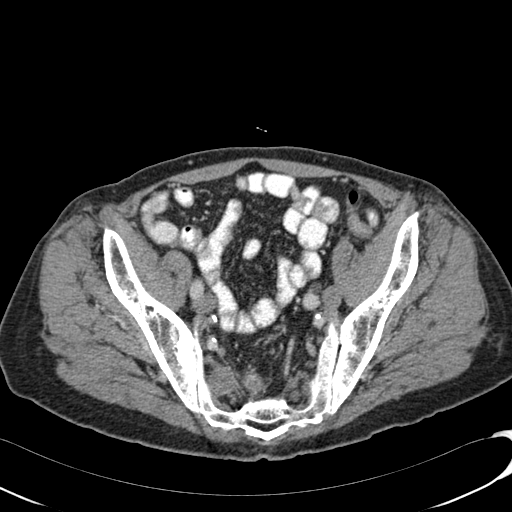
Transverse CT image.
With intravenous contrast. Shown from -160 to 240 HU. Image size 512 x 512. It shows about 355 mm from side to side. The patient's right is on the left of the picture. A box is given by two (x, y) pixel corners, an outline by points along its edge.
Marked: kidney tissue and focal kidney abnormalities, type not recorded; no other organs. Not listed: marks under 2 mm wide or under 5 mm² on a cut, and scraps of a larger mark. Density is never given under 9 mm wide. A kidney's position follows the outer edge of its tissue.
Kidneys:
This slice is about 10 cm below the level of the kidneys and shows no kidney.